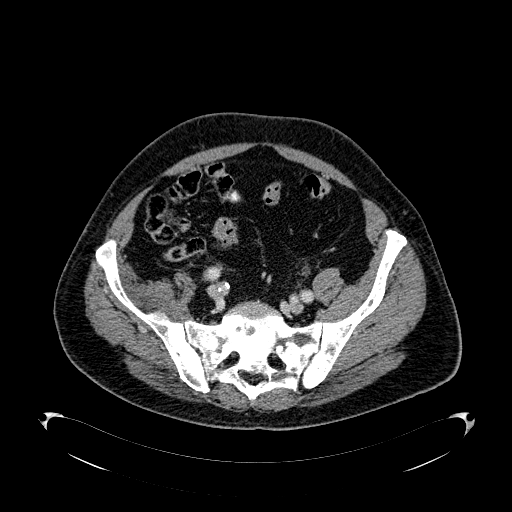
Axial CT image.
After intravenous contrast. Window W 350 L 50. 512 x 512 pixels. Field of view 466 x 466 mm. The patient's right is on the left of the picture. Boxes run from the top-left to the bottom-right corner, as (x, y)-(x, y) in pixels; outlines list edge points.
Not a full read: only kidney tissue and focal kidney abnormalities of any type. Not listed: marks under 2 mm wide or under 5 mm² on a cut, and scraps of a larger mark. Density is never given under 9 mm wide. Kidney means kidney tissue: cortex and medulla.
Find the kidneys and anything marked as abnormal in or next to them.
This slice is about 12 cm below the level of the kidneys and shows no kidney.